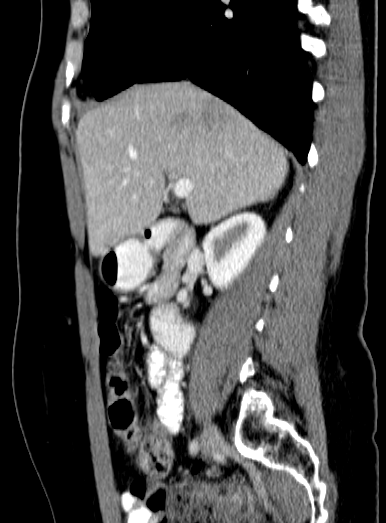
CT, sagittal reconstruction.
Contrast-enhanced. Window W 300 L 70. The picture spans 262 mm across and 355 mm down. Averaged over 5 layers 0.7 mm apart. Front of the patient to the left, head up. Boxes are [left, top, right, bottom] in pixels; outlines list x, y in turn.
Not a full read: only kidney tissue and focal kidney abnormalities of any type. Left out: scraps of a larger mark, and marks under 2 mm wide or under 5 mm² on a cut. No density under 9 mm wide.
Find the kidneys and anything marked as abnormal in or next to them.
The right renal parenchyma is at [201, 210, 267, 290].
No lesion is recorded in the right kidney on this cut.